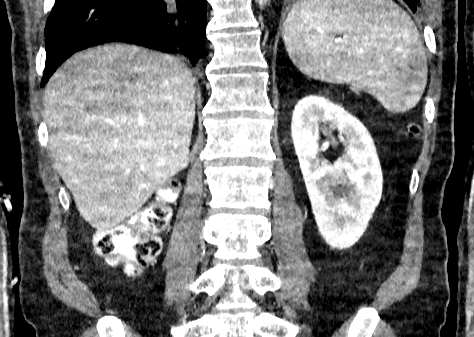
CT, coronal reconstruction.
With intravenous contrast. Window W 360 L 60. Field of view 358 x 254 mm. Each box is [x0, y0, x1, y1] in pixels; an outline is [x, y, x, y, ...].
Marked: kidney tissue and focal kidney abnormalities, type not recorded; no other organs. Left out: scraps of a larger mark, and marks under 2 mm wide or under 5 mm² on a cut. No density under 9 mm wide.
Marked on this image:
The right kidney is absent. Left kidney tissue: outline [309, 95, 325, 98, 343, 107, 346, 111, 351, 113, 369, 132, 375, 145, 376, 155, 380, 162, 383, 177, 380, 201, 374, 210, 364, 233, 353, 245, 346, 249, 337, 249, 331, 246, 320, 233, 319, 227, 316, 223, 315, 216, 312, 212, 312, 206, 309, 201, 307, 188, 305, 186, 301, 167, 299, 164, 299, 159, 295, 151, 292, 139, 292, 115, 294, 113, 296, 104, 304, 97].
No abnormality is recorded in the left kidney on this cut.